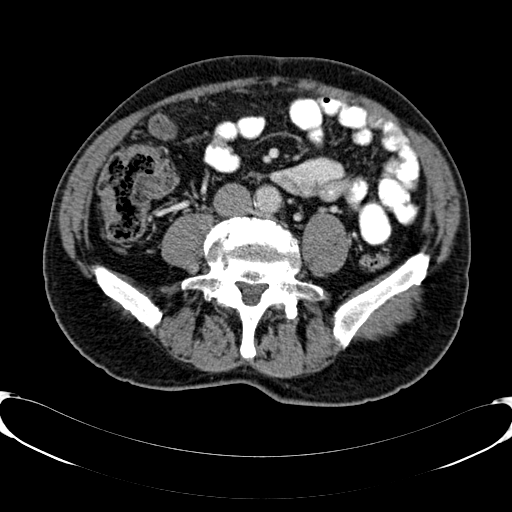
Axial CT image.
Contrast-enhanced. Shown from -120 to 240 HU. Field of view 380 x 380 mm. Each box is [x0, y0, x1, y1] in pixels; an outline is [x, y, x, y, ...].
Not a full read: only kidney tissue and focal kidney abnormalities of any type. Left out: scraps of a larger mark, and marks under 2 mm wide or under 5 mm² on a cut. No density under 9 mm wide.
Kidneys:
No kidney is on this slice, which lies less than 3 cm below the level of the kidneys.